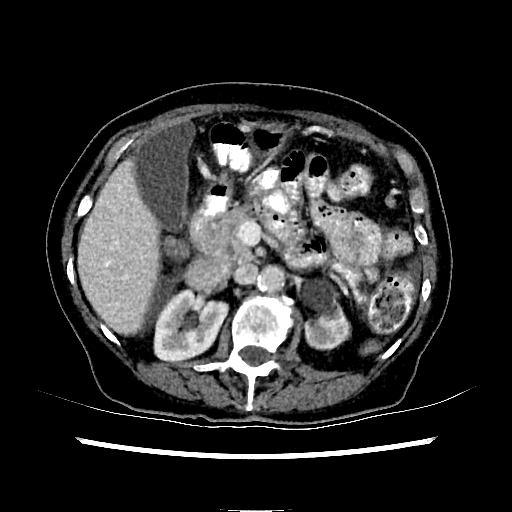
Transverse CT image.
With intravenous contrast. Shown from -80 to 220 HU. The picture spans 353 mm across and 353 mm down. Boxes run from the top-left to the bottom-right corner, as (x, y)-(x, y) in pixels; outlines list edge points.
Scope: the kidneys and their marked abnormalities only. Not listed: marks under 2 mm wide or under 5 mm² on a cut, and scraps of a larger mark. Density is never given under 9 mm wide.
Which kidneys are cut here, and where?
Right kidney tissue: (153, 288)-(230, 363). Left kidney tissue: (303, 305)-(352, 350), at the level of its middle third.
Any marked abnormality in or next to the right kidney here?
No. No focal abnormality is recorded in the right kidney on this cut.
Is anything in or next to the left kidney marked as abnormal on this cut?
No. No focal abnormality is marked in the left kidney on this image.